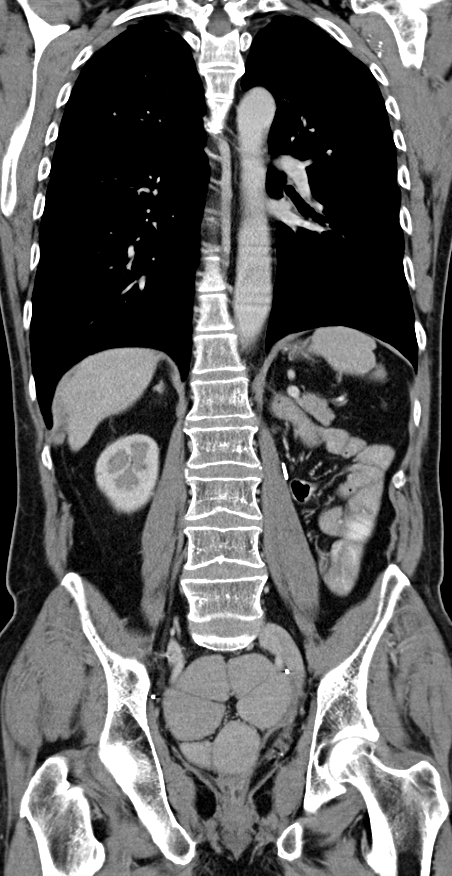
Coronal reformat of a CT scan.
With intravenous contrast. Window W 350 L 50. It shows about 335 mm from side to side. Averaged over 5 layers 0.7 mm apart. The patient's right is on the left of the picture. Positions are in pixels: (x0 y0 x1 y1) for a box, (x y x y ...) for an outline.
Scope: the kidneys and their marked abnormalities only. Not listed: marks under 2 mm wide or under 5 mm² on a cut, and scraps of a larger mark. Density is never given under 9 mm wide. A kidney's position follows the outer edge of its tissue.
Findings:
Right kidney (94 432 161 514). The left kidney is not seen on this cut.
The right kidney shows no marked abnormality here.